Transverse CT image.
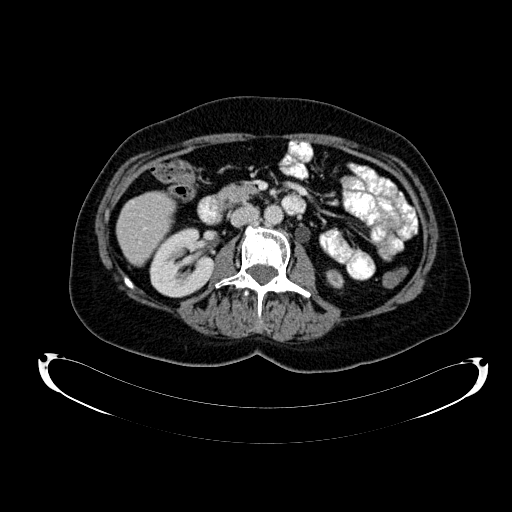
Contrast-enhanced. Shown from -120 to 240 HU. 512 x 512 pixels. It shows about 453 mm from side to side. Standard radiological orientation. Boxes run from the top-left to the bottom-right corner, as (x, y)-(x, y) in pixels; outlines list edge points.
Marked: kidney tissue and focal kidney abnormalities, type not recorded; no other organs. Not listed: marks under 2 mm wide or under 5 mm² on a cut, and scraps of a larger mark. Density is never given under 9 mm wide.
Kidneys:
Right kidney tissue: outline (184, 229) (197, 229) (199, 238) (194, 248) (187, 249) (183, 255) (176, 260) (176, 262) (180, 263) (181, 267) (179, 270) (179, 273) (183, 275) (187, 274) (188, 272) (192, 272) (197, 267) (198, 261) (203, 257) (212, 260) (212, 262) (214, 263) (214, 270) (212, 271) (212, 274) (207, 283) (196, 292) (181, 297) (164, 295) (158, 292) (151, 283) (151, 263) (153, 262) (155, 254) (160, 245) (167, 238) (183, 231); the slice crosses its interpolar region. Left kidney tissue: outline (330, 270) (337, 271) (340, 274) (342, 278) (342, 286) (341, 287) (338, 288) (330, 284) (328, 279) (328, 272), cut through its lower pole.
No focal abnormality is marked in either kidney on this image.